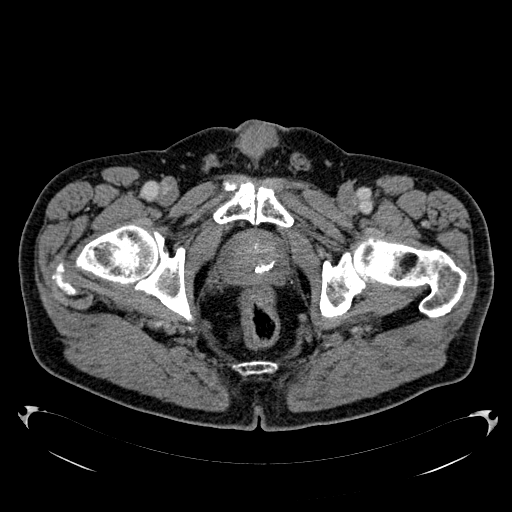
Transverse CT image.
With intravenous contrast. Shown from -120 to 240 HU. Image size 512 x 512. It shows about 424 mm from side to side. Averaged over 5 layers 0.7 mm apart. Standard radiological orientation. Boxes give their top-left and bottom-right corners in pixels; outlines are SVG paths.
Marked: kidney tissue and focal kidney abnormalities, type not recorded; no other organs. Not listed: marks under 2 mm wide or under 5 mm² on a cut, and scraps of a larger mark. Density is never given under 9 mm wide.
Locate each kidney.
This slice is about 20 cm below the level of the kidney and shows no kidney.
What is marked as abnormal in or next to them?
None.